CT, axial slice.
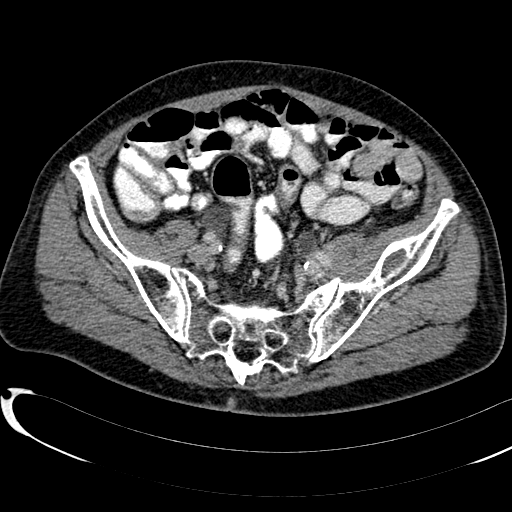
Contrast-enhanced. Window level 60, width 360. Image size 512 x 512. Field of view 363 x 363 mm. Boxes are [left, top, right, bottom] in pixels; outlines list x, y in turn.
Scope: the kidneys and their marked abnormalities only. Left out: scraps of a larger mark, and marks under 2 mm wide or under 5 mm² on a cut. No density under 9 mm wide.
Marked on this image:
The slice lies below the level of the kidneys, by about 5 cm; no kidney tissue is cut.